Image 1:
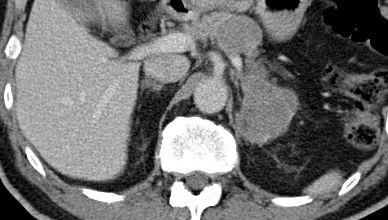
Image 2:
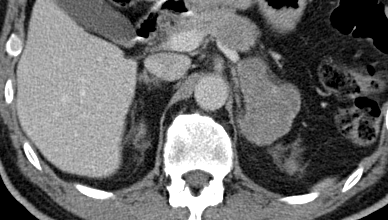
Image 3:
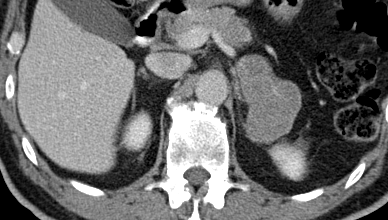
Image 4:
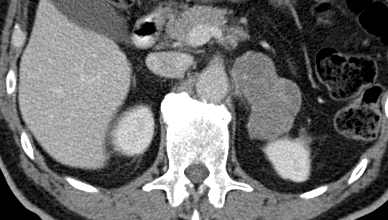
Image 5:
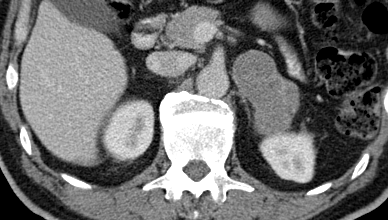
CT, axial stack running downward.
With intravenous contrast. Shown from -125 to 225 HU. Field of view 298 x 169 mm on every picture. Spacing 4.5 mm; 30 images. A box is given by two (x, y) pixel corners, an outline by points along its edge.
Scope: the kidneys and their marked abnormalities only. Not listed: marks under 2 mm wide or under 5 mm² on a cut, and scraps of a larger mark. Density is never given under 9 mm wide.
Right kidney: first seen on image 2. Left kidney: first seen on image 3. Images 1 to 5: no abnormality recorded.
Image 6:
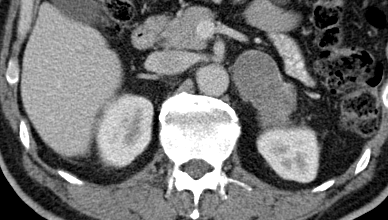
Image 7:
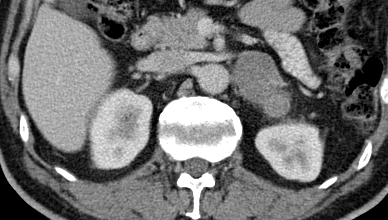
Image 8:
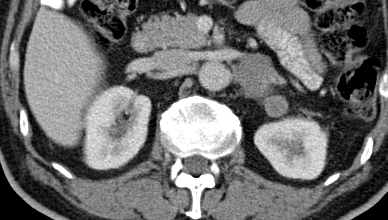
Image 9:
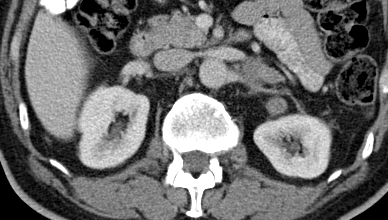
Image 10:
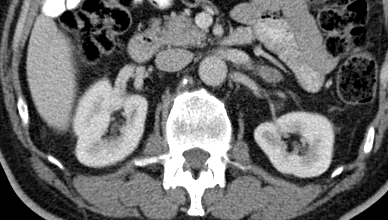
On image 9, right kidney (76, 84)-(152, 170) and left kidney (252, 113)-(333, 180). Images 6 to 10: no abnormality recorded.
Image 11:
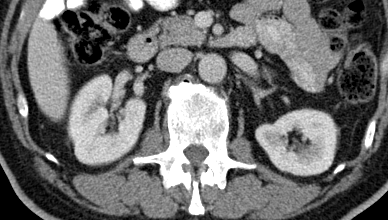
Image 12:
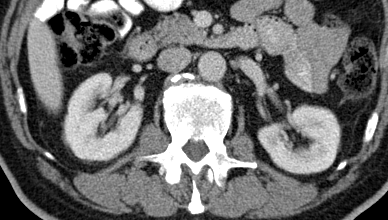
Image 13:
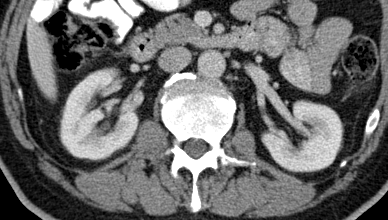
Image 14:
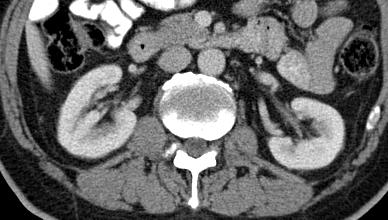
On image 11, right kidney (66, 74)-(148, 165) and left kidney (255, 106)-(339, 178). No abnormality is marked on images 11 to 14.
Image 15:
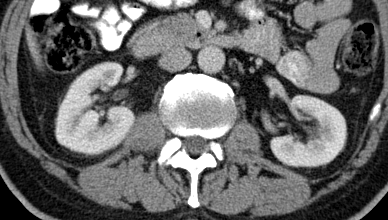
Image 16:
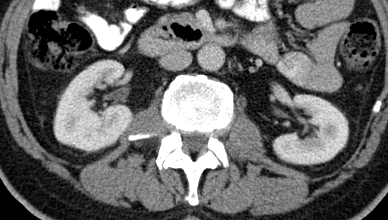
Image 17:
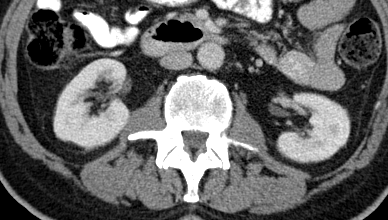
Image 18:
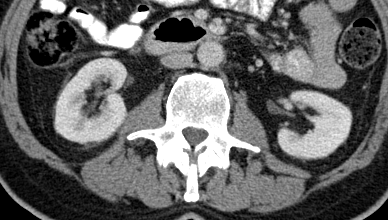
Image 15: right kidney (54, 59)-(136, 156) and left kidney (269, 93)-(348, 169). Images 15 to 18: no abnormality recorded.
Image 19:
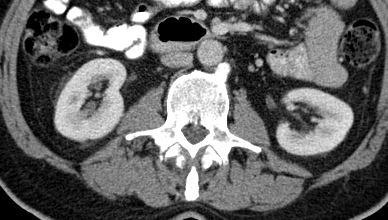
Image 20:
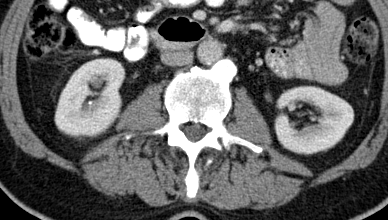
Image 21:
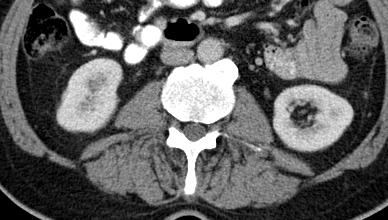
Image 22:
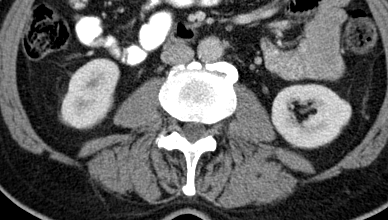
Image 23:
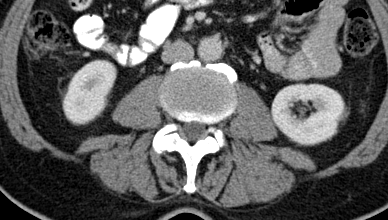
On image 19, right kidney (53, 56)-(128, 143) and left kidney (274, 86)-(355, 157). Images 19 to 23: no abnormality recorded.
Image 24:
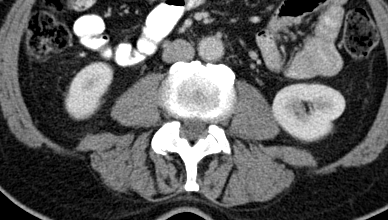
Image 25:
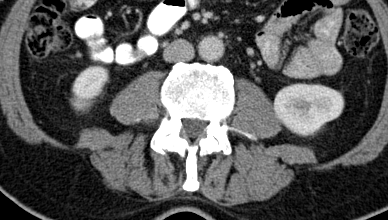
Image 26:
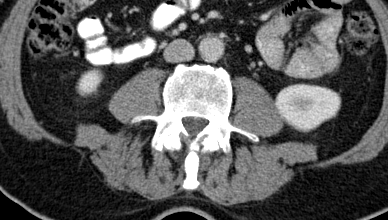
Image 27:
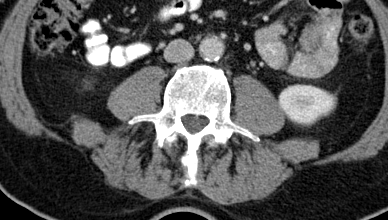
On image 27, left kidney (278, 83)-(338, 126). Images 24 to 27: no abnormality recorded. The right kidney ends on image 26.
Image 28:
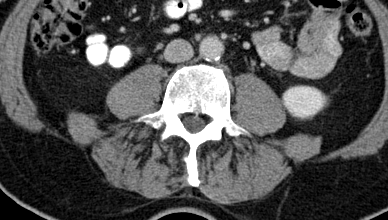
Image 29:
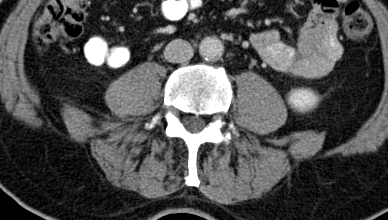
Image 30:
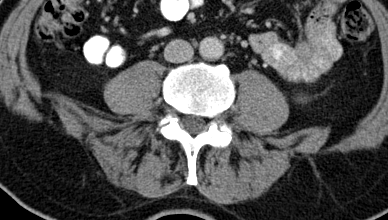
No abnormality is marked on images 28 to 30. Left kidney: last seen on image 29.
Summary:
The right kidney measures about 12.5 cm from pole to pole (tissue volume about 200 mL), with no marked abnormalities.
Left kidney: about 14 cm long, about 200 mL of kidney tissue, no marked abnormalities.